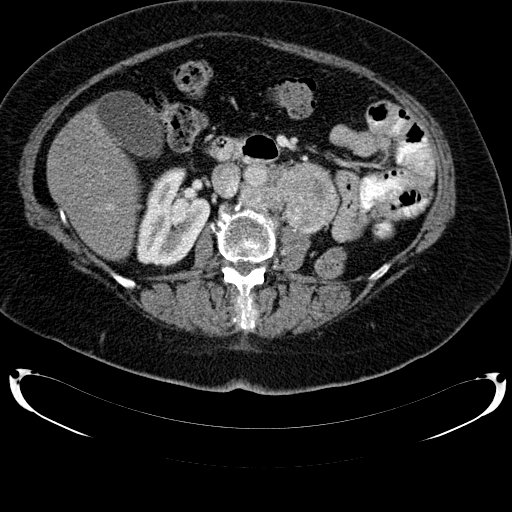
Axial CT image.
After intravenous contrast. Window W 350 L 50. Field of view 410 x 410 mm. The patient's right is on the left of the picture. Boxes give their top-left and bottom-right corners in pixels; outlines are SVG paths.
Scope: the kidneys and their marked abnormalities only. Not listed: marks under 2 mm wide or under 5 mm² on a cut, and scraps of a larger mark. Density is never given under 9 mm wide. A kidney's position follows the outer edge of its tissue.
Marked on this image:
Right kidney tissue: outline M174 171H182L184 173V181L178 188H176V197L174 195L172 199L171 220L173 222L171 223V229L173 231L174 230V212L172 207L174 205H193L200 200L206 201L209 205L208 218L200 234L196 237L191 247L186 251L185 255L181 259L175 260L167 264L158 262H144L137 256V250L141 242L142 224L144 219L148 215V208L150 205L149 202L159 182L167 174Z. There is no left kidney.
The right kidney shows no marked focal abnormality here.